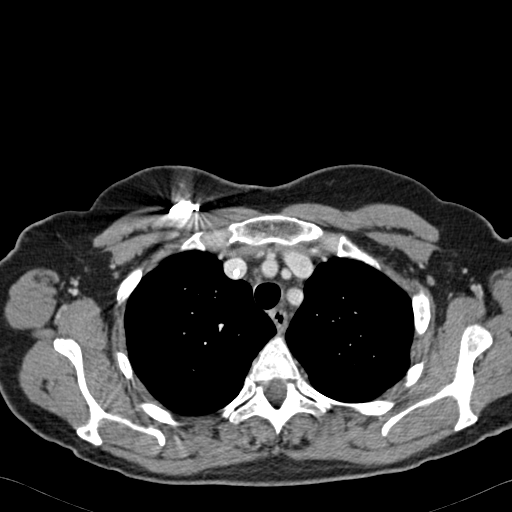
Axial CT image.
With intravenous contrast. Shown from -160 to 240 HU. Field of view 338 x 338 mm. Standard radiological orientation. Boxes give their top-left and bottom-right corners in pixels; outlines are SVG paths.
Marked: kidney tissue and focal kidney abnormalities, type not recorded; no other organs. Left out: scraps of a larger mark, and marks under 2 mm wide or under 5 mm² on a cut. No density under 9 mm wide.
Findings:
No kidney is on this slice, which lies about 19 cm above the level of the kidneys.